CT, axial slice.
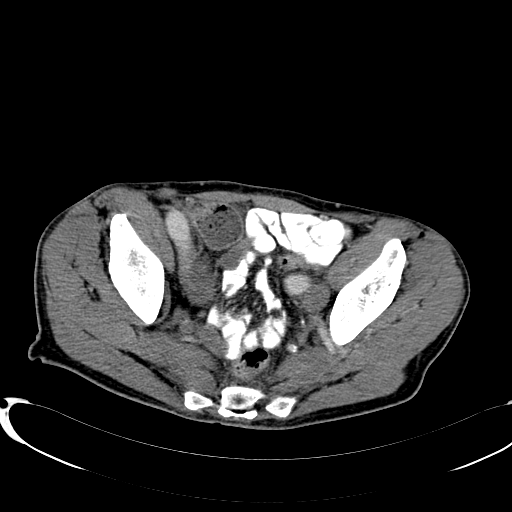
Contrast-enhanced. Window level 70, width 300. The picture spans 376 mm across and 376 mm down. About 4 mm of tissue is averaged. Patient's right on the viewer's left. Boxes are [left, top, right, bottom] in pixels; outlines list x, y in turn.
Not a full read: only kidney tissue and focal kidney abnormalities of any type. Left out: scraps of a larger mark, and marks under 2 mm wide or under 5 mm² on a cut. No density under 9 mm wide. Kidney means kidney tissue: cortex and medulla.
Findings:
No kidney is on this slice, which lies about 14 cm below the level of the kidneys.